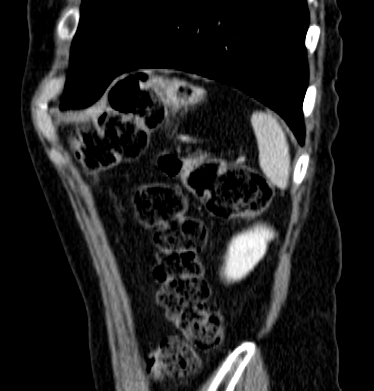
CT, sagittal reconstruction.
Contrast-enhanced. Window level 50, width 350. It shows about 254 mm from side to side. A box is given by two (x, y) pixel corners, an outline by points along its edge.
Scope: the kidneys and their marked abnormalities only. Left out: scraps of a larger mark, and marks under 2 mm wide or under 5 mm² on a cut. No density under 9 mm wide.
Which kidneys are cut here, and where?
Left kidney tissue: (221, 224)-(275, 283).
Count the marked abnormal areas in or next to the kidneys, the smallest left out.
None.
No focal abnormality is marked in the left kidney on this image.